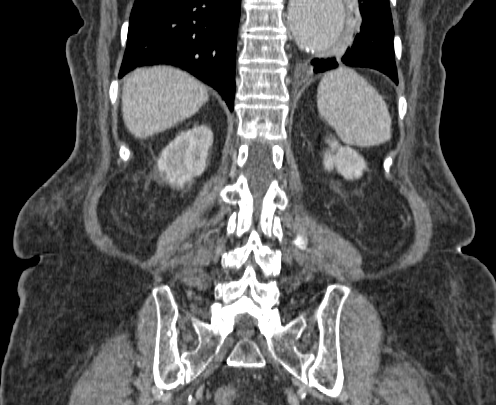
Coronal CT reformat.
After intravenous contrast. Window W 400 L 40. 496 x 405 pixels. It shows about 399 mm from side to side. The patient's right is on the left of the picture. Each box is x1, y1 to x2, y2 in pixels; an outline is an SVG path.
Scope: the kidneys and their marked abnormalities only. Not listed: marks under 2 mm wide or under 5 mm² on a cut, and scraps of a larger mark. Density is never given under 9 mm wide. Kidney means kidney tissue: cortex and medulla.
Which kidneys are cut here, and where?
Right kidney tissue: outline M195 125H205L209 127L213 135V141L208 149V155L205 160V170L201 175L196 177L189 186H173L167 181V176L165 175L166 173L158 170L159 157L171 140L179 134H182L185 131L191 129Z. Left kidney x1=322 y1=137 x2=369 y2=181.
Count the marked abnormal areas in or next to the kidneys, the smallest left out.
Two.
The right kidney has an abnormality of 16 x 11 mm, lateral part, at x1=147 y1=169 x2=168 y2=184; mean about 15 HU, lower than the kidney tissue beside it (about 115 HU).
14 x 5 mm abnormality of the right kidney, medial part, at x1=204 y1=146 x2=213 y2=166.